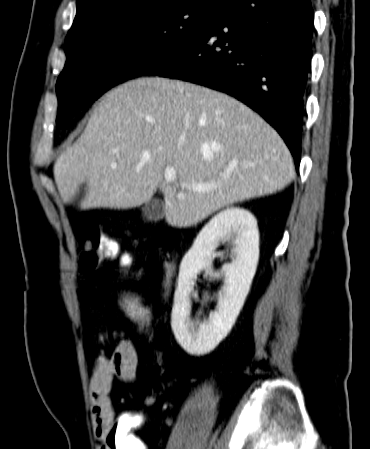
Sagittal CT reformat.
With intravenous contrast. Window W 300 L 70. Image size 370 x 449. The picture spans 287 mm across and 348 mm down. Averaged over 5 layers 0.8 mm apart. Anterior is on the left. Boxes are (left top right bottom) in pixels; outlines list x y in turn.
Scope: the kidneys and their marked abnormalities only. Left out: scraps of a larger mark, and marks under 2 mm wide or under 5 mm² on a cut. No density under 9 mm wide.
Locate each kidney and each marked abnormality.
Right kidney tissue: outline (229 208 240 208 246 210 251 213 253 217 256 219 260 236 260 256 258 259 256 272 252 280 252 284 244 299 243 305 234 325 210 352 207 354 203 354 201 356 193 356 189 354 177 341 171 327 171 314 174 307 180 265 184 256 192 247 194 240 207 223 217 213).
No focal abnormality is marked in the right kidney on this image.